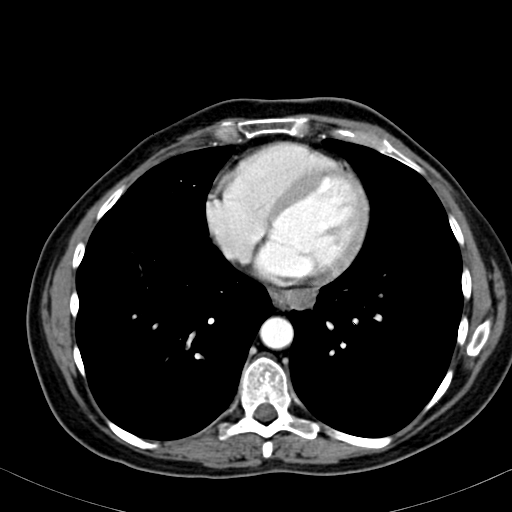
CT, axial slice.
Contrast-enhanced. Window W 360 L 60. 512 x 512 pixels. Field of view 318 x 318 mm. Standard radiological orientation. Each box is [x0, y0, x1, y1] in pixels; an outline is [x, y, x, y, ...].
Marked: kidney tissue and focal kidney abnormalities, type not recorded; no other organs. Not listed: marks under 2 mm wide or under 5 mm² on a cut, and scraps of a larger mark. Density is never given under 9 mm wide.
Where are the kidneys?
The slice lies above the level of the kidneys, by roughly 9 cm; no kidney tissue is cut.
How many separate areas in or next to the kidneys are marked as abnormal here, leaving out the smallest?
None.